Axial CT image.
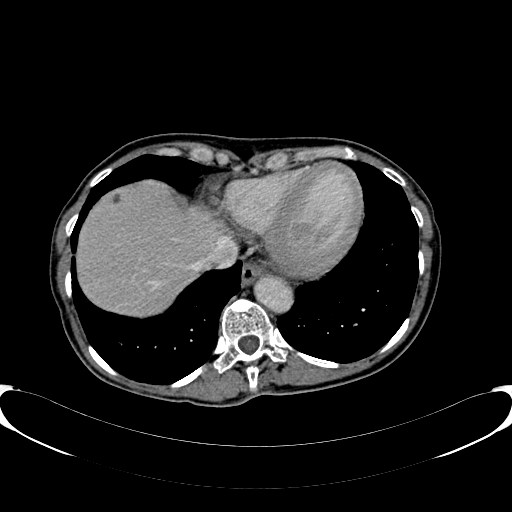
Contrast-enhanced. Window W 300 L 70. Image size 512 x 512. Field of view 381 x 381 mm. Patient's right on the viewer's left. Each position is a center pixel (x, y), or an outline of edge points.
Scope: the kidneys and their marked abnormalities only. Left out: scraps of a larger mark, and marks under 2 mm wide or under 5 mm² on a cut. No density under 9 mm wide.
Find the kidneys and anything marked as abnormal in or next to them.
No kidney is on this slice, which lies roughly 4 cm above the level of the kidneys.